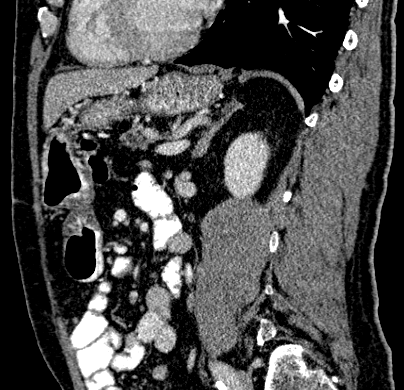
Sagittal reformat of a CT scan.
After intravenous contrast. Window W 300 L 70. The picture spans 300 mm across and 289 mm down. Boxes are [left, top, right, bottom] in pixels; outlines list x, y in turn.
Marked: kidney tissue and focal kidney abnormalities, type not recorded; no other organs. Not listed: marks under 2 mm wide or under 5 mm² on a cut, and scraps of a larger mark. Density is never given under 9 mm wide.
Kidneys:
Left kidney tissue: [222, 130, 272, 199].
No focal abnormality is marked in the left kidney on this image.